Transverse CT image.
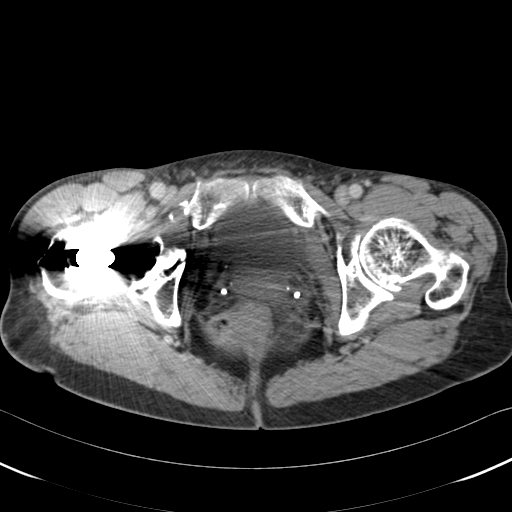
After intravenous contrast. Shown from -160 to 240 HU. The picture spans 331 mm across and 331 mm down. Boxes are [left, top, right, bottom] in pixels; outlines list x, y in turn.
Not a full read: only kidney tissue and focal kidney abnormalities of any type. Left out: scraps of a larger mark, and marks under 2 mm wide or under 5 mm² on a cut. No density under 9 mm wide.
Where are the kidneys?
The slice lies below the level of the kidneys, by about 12 cm; no kidney tissue is cut.
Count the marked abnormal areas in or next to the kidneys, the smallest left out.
None.